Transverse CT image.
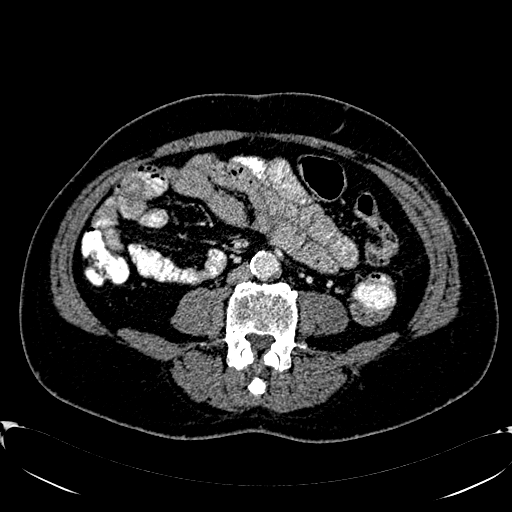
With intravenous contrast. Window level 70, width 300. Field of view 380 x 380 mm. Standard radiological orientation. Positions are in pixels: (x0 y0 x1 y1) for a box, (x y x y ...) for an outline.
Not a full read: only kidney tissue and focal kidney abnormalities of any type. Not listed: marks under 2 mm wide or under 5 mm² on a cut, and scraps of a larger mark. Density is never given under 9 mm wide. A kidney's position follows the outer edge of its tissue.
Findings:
The slice lies below the level of the kidney, by less than 3 cm; no kidney tissue is cut.